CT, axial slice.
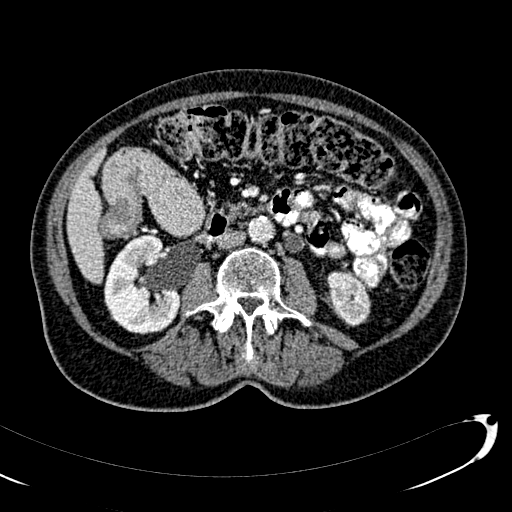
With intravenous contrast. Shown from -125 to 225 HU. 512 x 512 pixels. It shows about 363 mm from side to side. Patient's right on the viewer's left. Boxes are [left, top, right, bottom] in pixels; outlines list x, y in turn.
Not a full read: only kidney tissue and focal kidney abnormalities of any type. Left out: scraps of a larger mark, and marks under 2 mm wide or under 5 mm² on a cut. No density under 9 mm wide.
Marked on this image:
Right kidney tissue: outline [145, 236, 158, 238, 161, 241, 162, 248, 161, 252, 159, 253, 159, 258, 154, 264, 148, 264, 146, 261, 145, 261, 138, 266, 137, 275, 135, 276, 134, 280, 134, 285, 136, 288, 139, 289, 147, 289, 149, 306, 153, 306, 158, 301, 158, 296, 163, 295, 165, 292, 173, 291, 178, 293, 179, 309, 176, 313, 175, 319, 165, 329, 141, 334, 135, 333, 134, 331, 124, 329, 111, 316, 109, 307, 107, 306, 106, 302, 106, 282, 107, 276, 110, 273, 111, 265, 116, 260, 117, 255, 131, 241], cut through its mid portion. Left kidney tissue: outline [331, 272, 348, 272, 349, 274, 357, 278, 359, 281, 361, 281, 367, 288, 368, 297, 370, 298, 370, 315, 368, 316, 365, 322, 351, 326, 350, 324, 344, 322, 339, 316, 336, 315, 336, 313, 333, 310, 333, 307, 331, 306, 330, 286, 327, 282, 327, 276], cut through its lower pole.
No focal abnormality is marked in either kidney on this image.